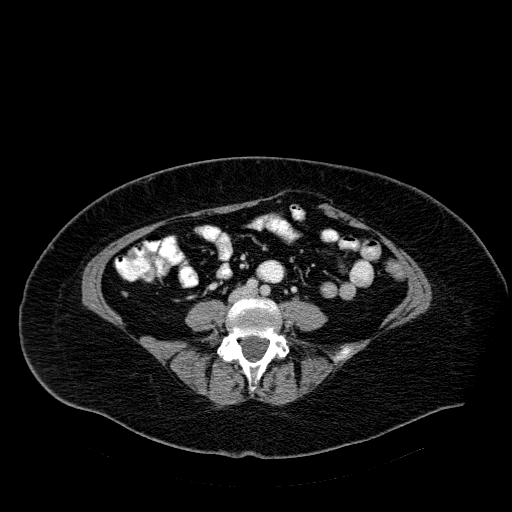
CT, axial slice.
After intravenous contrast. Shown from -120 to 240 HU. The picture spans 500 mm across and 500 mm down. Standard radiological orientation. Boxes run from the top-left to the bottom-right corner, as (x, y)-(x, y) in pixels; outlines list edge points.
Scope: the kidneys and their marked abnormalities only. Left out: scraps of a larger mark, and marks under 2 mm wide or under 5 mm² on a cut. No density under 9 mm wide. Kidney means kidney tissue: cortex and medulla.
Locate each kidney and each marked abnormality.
The slice lies below the level of the kidneys, by roughly 5 cm; no kidney tissue is cut.